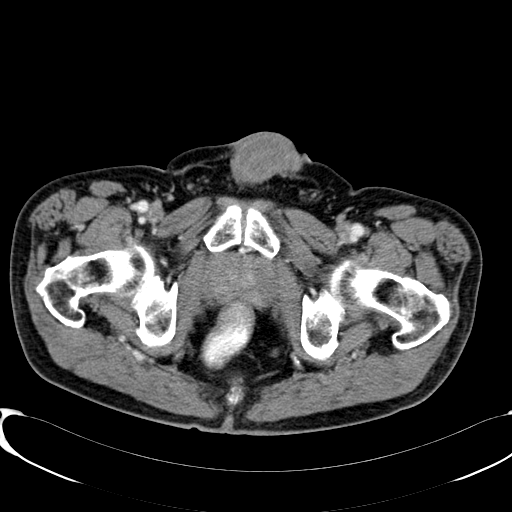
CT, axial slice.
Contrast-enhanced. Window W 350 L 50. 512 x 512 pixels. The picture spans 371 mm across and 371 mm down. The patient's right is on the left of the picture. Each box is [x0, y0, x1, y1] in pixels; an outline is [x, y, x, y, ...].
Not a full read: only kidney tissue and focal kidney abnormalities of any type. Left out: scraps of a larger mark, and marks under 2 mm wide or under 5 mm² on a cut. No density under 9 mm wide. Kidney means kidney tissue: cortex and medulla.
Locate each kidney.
The slice lies below the level of the kidneys, by roughly 20 cm; no kidney tissue is cut.
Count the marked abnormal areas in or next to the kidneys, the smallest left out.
None.